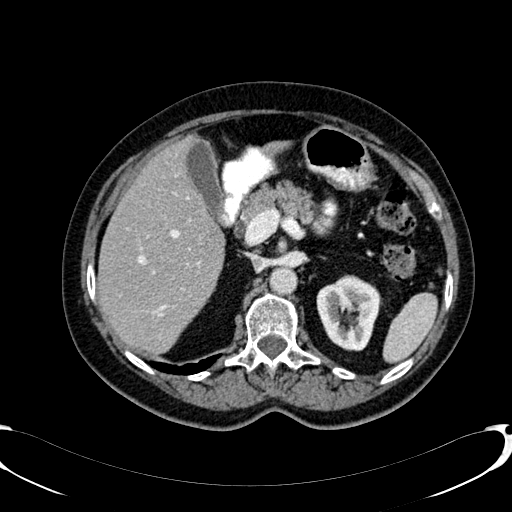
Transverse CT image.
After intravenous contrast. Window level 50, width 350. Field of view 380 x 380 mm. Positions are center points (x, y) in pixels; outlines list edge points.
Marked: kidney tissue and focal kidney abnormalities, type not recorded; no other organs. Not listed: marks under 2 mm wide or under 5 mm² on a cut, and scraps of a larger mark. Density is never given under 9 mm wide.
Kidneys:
This cut lies at the very end of the right kidney. Left kidney tissue: outline (345, 276) (353, 276) (354, 278) (360, 279) (363, 282) (371, 284) (379, 292) (380, 296) (379, 313) (377, 314) (376, 321) (373, 324) (371, 338) (369, 339) (368, 344) (365, 348) (359, 351) (344, 349) (334, 344) (327, 335) (318, 313) (317, 296) (319, 291) (323, 287) (330, 286) (331, 284) (336, 283) (338, 280) (344, 278).
The left kidney shows no marked lesion here.